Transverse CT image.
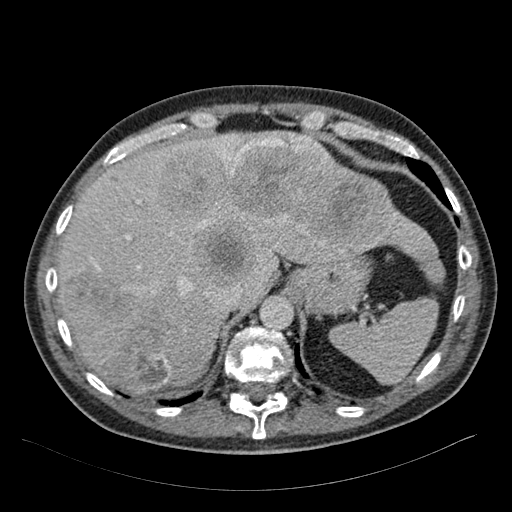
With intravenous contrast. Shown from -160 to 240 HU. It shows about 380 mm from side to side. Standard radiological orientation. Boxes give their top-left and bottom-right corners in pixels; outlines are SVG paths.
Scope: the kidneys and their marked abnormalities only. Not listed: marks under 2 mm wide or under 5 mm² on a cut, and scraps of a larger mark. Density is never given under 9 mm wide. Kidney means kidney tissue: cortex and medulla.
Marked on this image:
This slice is less than 3 cm above the level of the kidneys and shows no kidney.